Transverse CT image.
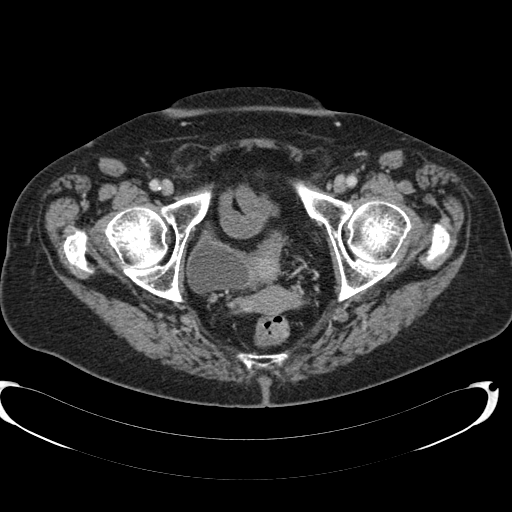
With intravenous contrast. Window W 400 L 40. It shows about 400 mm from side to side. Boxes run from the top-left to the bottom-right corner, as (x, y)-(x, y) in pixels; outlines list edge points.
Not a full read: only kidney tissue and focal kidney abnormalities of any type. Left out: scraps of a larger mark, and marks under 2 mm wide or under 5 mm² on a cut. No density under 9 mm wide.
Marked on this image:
No kidney is on this slice, which lies roughly 13 cm below the level of the kidneys.